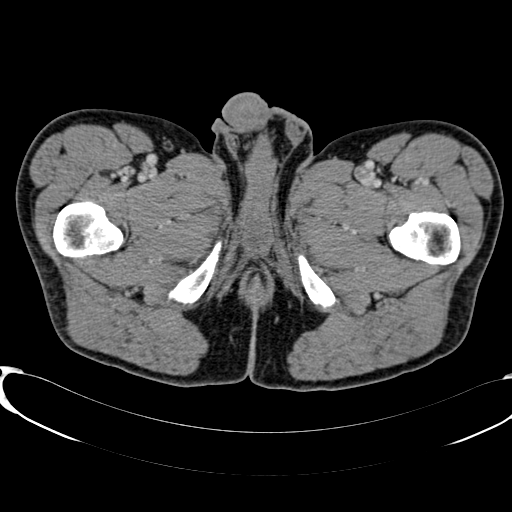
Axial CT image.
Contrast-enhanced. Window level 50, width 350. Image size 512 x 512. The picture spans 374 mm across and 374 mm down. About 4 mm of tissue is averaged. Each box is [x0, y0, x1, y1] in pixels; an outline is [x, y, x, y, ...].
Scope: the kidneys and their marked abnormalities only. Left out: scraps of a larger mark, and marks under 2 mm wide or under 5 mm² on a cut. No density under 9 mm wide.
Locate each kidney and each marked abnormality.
This slice is roughly 26 cm below the level of the kidneys and shows no kidney.